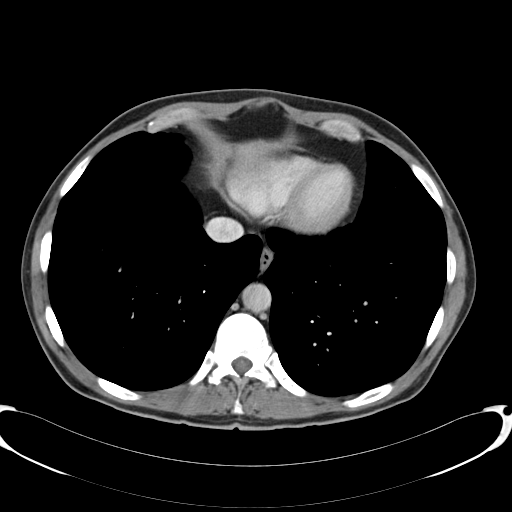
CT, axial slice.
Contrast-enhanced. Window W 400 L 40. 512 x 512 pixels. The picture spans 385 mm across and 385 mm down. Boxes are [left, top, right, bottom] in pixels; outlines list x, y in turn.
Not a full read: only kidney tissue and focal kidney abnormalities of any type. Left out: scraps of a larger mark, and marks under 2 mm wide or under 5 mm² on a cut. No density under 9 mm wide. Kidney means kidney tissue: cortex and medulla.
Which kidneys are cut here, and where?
The slice lies above the level of the kidneys, by roughly 7 cm; no kidney tissue is cut.
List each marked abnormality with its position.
None.